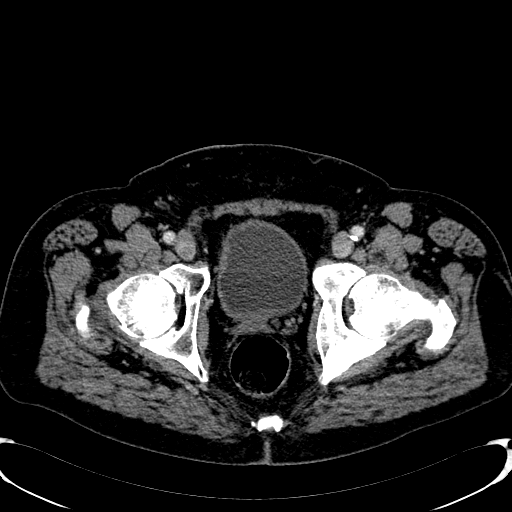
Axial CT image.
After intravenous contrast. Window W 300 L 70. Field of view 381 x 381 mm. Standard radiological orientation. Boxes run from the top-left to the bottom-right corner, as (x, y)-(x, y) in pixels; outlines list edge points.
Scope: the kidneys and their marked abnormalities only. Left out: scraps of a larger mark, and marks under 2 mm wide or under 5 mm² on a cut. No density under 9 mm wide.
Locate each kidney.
This slice is roughly 18 cm below the level of the kidneys and shows no kidney.
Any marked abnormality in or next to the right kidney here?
No.
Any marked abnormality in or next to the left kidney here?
No.